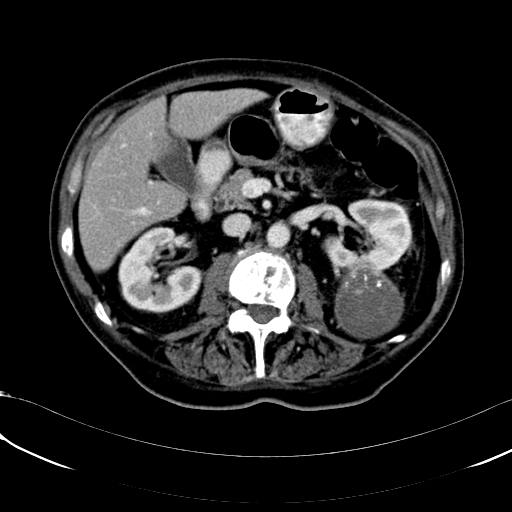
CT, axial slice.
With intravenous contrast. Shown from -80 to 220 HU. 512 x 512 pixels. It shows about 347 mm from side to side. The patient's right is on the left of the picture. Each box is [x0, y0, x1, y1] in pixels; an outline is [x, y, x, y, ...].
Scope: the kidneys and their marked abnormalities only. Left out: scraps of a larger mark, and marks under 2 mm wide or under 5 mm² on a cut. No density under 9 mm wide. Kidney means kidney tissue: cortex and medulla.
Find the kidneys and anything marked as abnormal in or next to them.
Right kidney tissue: outline [158, 227, 167, 227, 168, 229, 173, 229, 174, 234, 176, 235, 177, 240, 179, 241, 179, 245, 175, 245, 173, 249, 163, 249, 158, 254, 154, 255, 151, 260, 146, 264, 146, 266, 150, 270, 152, 270, 152, 281, 154, 283, 158, 283, 159, 285, 164, 285, 167, 282, 168, 276, 174, 270, 179, 269, 180, 267, 195, 267, 196, 269, 201, 271, 201, 283, 199, 284, 198, 291, 193, 296, 192, 300, 185, 302, 183, 305, 174, 308, 173, 310, 162, 311, 161, 313, 158, 313, 157, 311, 136, 308, 129, 302, 127, 302, 124, 296, 122, 295, 120, 282, 120, 264, 122, 258, 133, 247, 134, 243, 138, 241, 145, 233, 147, 233, 149, 230, 157, 229]; the slice crosses its interpolar region. Left kidney tissue: outline [363, 201, 392, 202, 392, 204, 395, 204, 396, 206, 402, 208, 403, 211, 407, 214, 410, 226, 410, 246, 407, 247, 403, 255, 384, 274, 377, 269, 369, 266, 356, 266, 346, 276, 339, 271, 335, 263, 329, 257, 325, 244, 327, 239, 329, 238, 339, 239, 349, 249, 347, 250, 348, 250, 360, 254, 366, 253, 373, 246, 373, 241, 370, 237, 369, 232, 365, 228, 361, 227, 354, 220, 349, 211, 350, 207, 353, 205, 352, 204, 357, 204, 358, 202].
The left kidney has a focal abnormality of 50 mm, posterior part, outline [355, 266, 370, 266, 378, 269, 397, 288, 404, 303, 402, 315, 398, 323, 389, 331, 376, 338, 358, 338, 350, 335, 341, 327, 334, 313, 338, 287, 346, 275]; average density 40 HU, hypodense to the adjacent parenchyma (135 HU).
No focal abnormality is recorded in the right kidney on this cut.